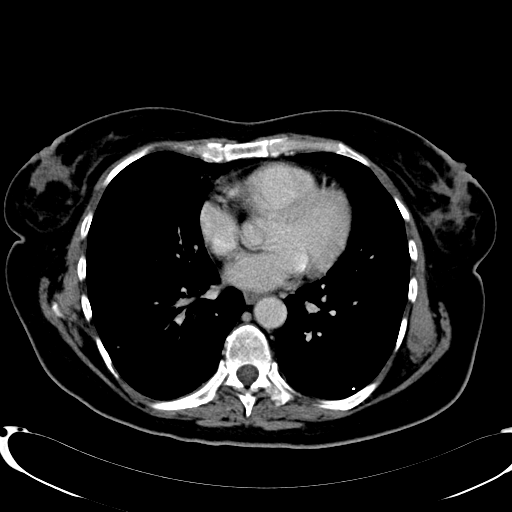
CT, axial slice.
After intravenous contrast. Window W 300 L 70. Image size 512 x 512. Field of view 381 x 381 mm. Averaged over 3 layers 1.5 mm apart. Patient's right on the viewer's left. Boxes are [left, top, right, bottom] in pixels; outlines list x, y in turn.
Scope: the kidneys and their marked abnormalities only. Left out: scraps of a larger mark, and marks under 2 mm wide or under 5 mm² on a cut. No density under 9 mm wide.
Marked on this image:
The slice lies above the level of the kidneys, by about 10 cm; no kidney tissue is cut.